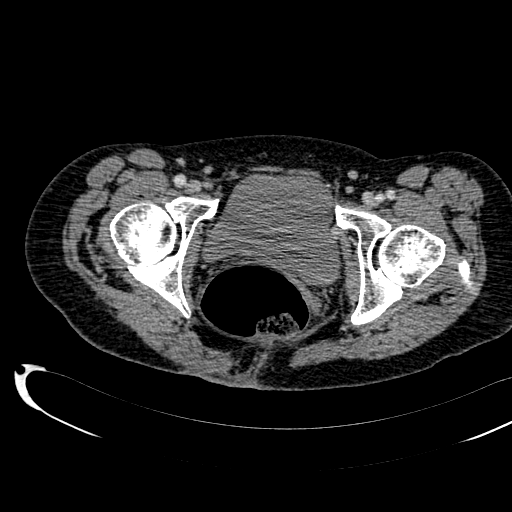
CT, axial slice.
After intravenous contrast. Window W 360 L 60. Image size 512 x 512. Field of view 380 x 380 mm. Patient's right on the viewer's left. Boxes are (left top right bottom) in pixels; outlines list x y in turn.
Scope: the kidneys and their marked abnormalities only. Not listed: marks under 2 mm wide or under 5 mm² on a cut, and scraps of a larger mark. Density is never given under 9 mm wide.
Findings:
The slice lies below the level of the kidneys, by roughly 21 cm; no kidney tissue is cut.